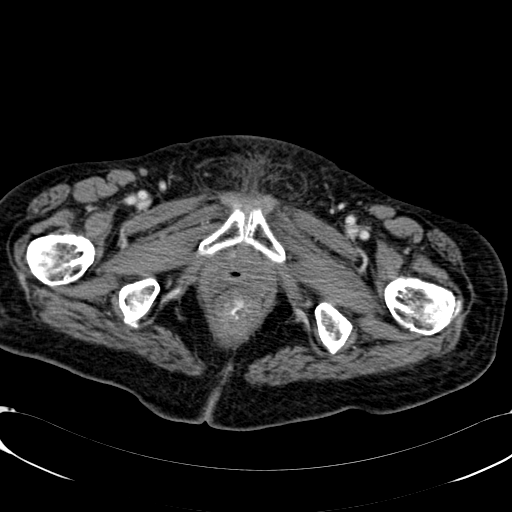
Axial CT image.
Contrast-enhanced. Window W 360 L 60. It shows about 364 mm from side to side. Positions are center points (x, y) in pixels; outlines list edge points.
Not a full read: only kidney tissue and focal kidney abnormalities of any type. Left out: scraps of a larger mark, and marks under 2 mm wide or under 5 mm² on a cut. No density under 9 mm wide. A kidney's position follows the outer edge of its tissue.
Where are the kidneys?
The slice lies below the level of the kidneys, by roughly 19 cm; no kidney tissue is cut.
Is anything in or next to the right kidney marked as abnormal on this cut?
No.
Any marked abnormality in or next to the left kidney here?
No.